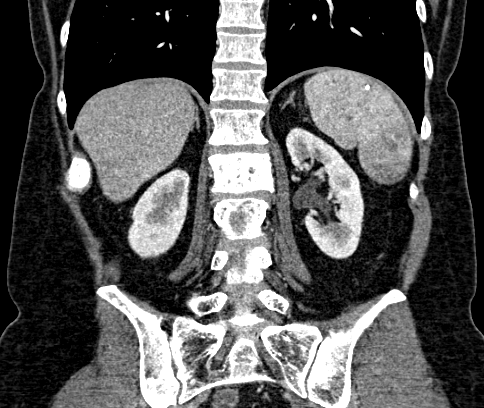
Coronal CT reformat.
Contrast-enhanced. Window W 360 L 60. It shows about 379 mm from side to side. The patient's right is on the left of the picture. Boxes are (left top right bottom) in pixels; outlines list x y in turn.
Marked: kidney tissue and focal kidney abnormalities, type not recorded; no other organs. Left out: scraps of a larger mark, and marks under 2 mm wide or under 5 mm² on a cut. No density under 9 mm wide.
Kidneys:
The right renal parenchyma is at (127 167 191 257). Left kidney (284 127 366 260).
No focal abnormality is recorded in either kidney on this cut.